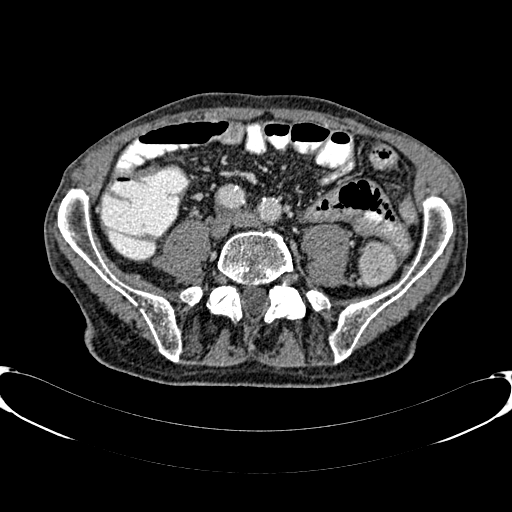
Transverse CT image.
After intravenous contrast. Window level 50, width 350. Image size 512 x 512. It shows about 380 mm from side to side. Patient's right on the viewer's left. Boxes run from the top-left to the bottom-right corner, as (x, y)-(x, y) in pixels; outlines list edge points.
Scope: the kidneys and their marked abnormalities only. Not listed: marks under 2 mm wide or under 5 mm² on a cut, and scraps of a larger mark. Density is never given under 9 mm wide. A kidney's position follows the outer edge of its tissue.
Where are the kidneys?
No kidney is on this slice, which lies roughly 7 cm below the level of the kidneys.
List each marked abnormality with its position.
None.